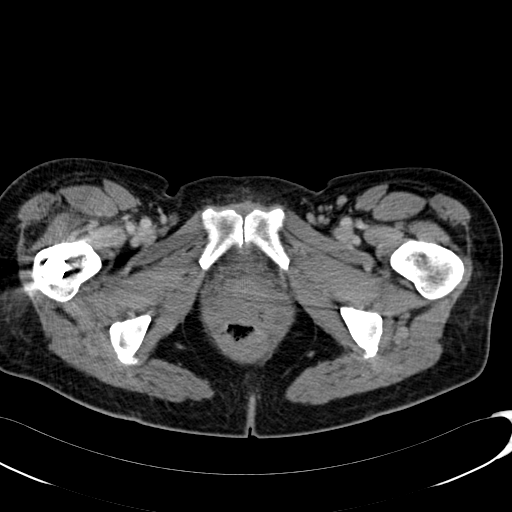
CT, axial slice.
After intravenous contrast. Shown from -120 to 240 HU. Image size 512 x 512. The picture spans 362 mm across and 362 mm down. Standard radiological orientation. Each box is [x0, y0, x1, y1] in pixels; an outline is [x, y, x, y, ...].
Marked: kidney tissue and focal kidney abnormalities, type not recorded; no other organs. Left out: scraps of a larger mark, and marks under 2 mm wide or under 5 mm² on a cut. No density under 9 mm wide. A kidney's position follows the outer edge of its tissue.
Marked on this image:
No kidney is on this slice, which lies roughly 23 cm below the level of the kidneys.